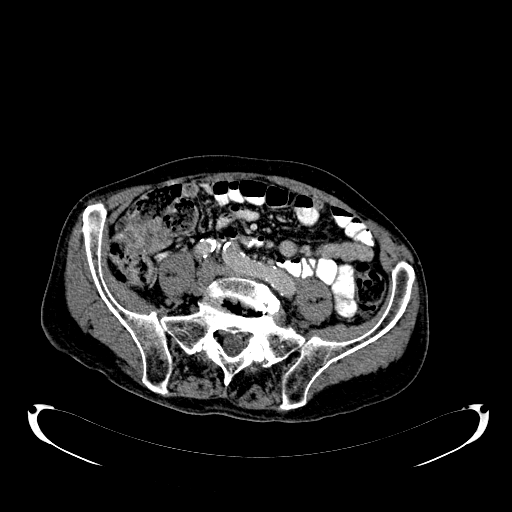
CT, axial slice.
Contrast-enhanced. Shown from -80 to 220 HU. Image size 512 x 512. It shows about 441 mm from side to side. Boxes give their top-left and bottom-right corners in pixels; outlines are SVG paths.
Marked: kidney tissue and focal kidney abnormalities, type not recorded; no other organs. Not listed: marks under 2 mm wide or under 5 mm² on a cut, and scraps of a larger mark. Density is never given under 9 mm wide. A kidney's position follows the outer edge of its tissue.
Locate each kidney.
The slice lies below the level of the kidneys, by less than 3 cm; no kidney tissue is cut.
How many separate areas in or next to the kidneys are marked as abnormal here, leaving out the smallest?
None.